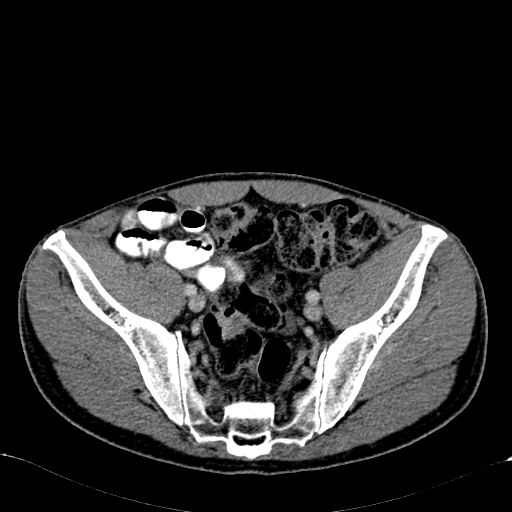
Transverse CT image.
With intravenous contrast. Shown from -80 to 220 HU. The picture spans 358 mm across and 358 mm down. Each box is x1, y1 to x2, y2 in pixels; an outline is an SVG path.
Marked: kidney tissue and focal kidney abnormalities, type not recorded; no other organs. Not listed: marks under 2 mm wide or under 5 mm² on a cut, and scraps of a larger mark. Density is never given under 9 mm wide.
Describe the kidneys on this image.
No kidney is on this slice, which lies about 10 cm below the level of the kidney.